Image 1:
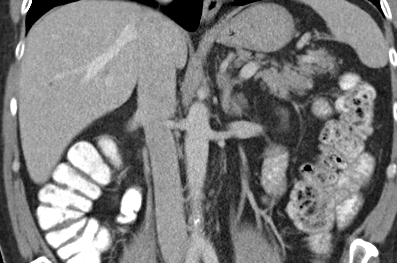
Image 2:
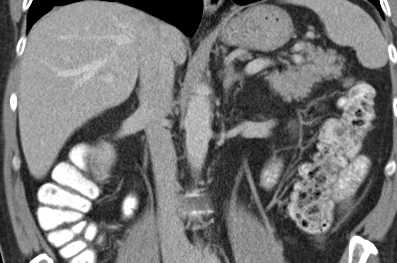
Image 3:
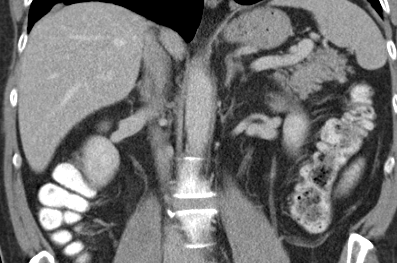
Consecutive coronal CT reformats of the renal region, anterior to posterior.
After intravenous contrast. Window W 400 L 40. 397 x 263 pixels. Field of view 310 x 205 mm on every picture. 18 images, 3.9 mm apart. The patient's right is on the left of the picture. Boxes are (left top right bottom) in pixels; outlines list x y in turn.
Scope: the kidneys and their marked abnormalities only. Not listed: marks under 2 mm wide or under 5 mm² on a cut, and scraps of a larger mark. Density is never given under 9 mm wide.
The right kidney comes into view on image 2. Left kidney: first seen on image 3. On image 3, right kidney (80 133 120 188) and left kidney (272 97 308 153). Images 1 to 3: no abnormality recorded.
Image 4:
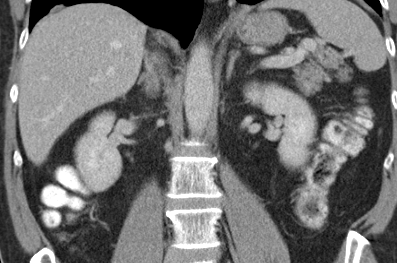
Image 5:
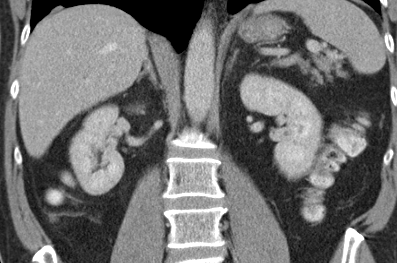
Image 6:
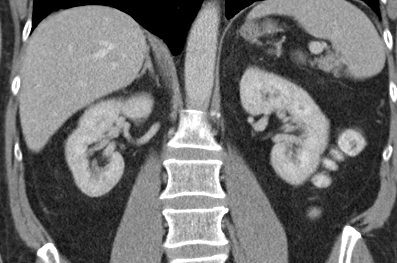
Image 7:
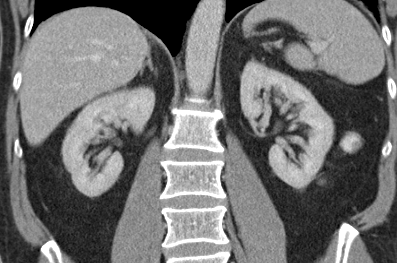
On image 5, right kidney (68 104 126 197) and left kidney (239 73 324 180). No abnormality is marked on images 4 to 7.
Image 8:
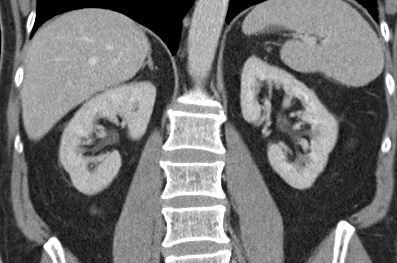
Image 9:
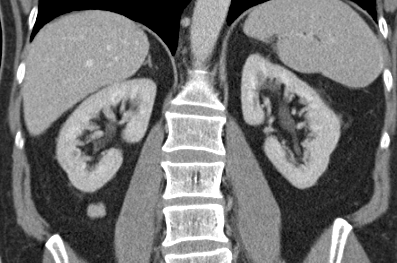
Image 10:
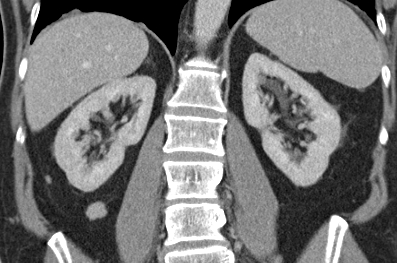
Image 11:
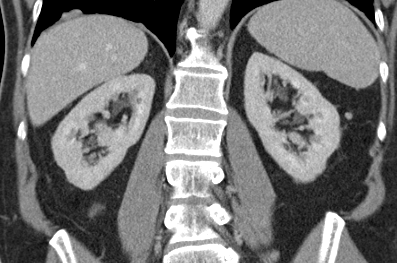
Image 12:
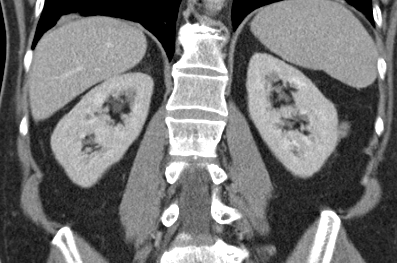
On image 12, right kidney (48 70 154 188) and left kidney (245 51 341 179). An abnormality on the left continues beyond image 12.
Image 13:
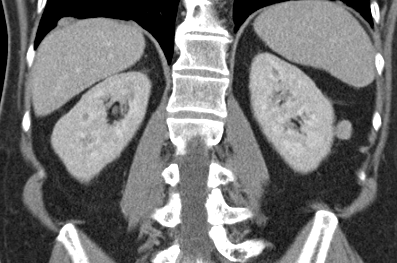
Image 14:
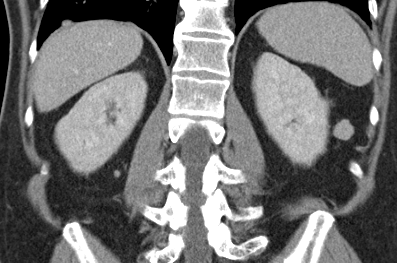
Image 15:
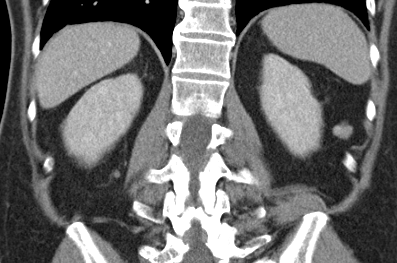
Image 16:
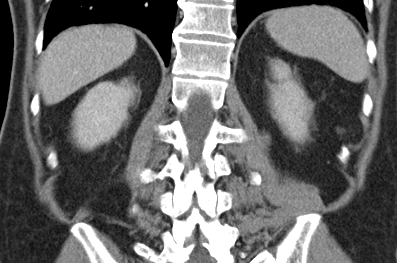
On image 16, right kidney (70 80 136 149) and left kidney (267 59 316 147). 17 mm abnormality of the left kidney, lateral lower pole, seen from image 12 to 15; on image 14 it is at (333 118 355 141); average density 90 HU, higher than the kidney tissue beside it (about 40 HU). Left kidney: last seen on image 16.
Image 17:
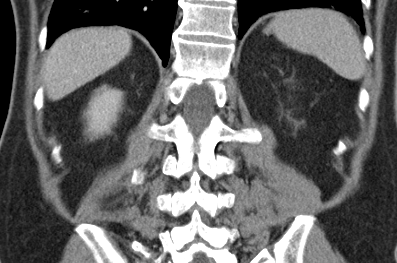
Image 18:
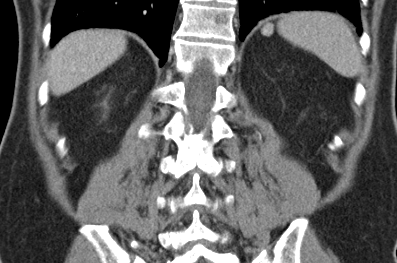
Image 17: right kidney (83 87 124 134). The right kidney ends on image 17.
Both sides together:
The right kidney measures about 11 cm from pole to pole (tissue volume about 150 mL), with no marked abnormalities.
Left kidney: about 11.5 cm long, about 150 mL of kidney tissue, one marked abnormality.